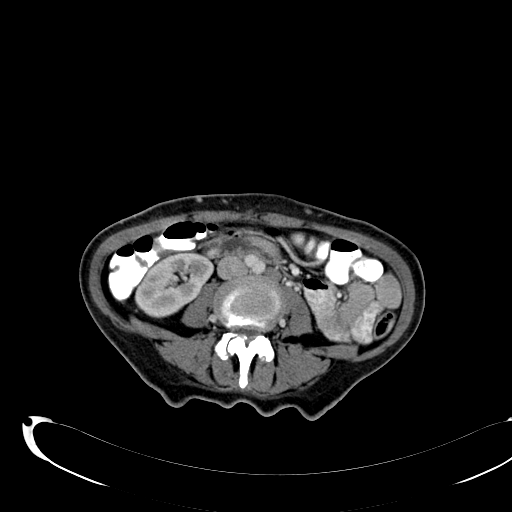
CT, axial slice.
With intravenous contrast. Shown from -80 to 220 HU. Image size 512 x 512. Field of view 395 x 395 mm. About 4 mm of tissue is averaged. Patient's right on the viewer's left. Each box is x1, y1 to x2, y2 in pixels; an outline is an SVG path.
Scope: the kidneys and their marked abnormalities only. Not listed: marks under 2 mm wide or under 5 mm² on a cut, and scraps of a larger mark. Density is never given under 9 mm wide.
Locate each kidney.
The right renal parenchyma is at x1=133 y1=251 x2=216 y2=319, at the level of its lower third. No left kidney on this image.
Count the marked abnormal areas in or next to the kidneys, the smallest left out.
None.
No focal abnormality is marked in the right kidney on this image.